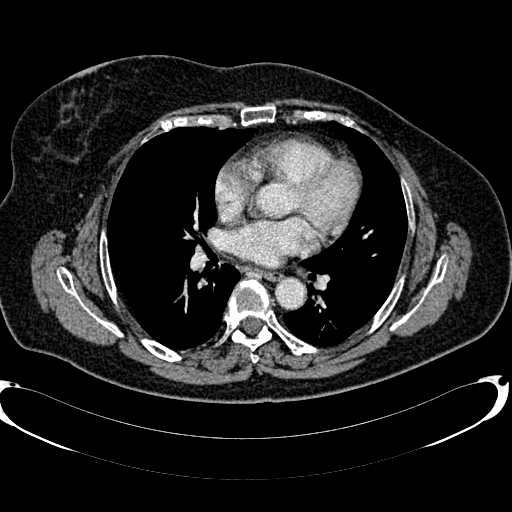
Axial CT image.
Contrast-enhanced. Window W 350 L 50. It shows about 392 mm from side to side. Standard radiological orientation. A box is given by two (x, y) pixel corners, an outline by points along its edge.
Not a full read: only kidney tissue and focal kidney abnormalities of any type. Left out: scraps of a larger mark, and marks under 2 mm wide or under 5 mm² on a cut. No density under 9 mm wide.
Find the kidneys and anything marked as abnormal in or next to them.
The slice lies above the level of the kidneys, by roughly 12 cm; no kidney tissue is cut.